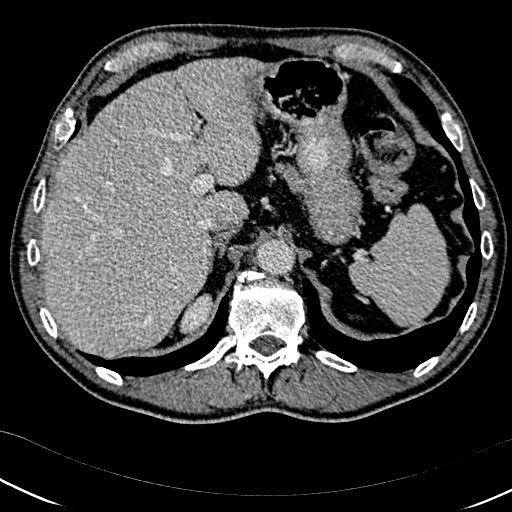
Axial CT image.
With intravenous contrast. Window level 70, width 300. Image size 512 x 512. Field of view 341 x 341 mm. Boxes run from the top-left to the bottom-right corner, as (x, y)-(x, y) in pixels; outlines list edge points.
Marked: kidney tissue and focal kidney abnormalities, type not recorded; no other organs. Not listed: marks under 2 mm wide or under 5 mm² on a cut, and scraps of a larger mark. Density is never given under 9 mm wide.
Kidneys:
Right kidney tissue: outline (204, 294) (212, 297) (213, 302) (212, 312) (210, 313) (209, 318) (207, 319) (206, 323) (202, 324) (200, 327) (193, 327) (192, 329) (187, 330) (186, 332) (182, 332) (180, 330) (180, 321) (182, 320) (183, 315) (188, 310) (189, 306) (198, 297) (203, 296), cut through its upper pole. The left renal parenchyma is at (348, 312)-(364, 323).
No focal abnormality is marked in either kidney on this image.